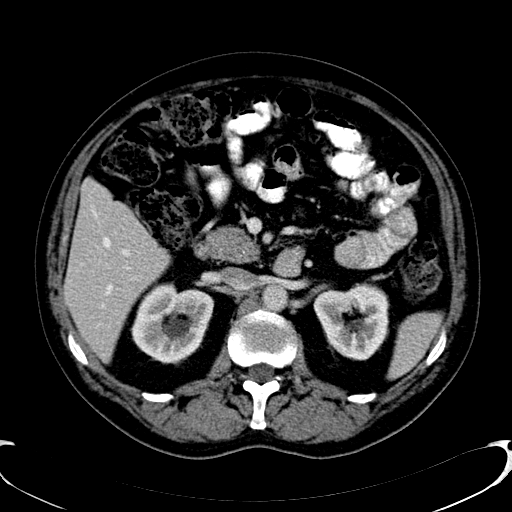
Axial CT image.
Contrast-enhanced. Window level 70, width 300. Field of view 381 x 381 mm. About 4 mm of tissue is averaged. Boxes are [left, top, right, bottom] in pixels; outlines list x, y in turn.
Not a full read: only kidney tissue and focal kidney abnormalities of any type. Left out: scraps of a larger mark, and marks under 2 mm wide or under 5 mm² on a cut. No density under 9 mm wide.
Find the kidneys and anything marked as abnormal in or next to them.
Right kidney tissue: [130, 282, 216, 365]. Left kidney tissue: [312, 283, 390, 363].
No focal abnormality is recorded in either kidney on this cut.